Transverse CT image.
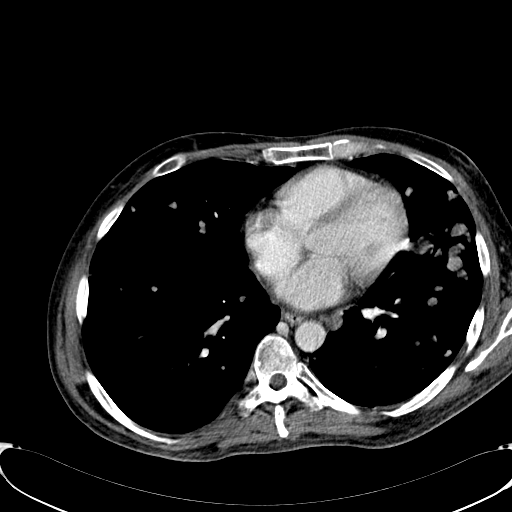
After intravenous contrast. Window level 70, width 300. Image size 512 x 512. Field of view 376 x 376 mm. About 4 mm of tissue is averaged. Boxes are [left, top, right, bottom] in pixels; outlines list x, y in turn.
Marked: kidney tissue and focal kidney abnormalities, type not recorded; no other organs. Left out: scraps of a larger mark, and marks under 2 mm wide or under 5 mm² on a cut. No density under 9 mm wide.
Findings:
This slice is about 11 cm above the level of the kidneys and shows no kidney.